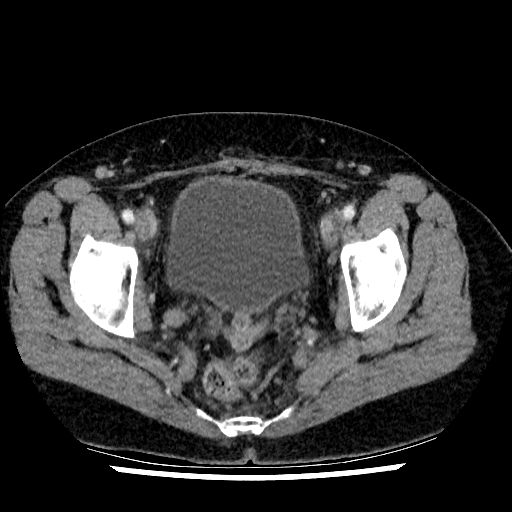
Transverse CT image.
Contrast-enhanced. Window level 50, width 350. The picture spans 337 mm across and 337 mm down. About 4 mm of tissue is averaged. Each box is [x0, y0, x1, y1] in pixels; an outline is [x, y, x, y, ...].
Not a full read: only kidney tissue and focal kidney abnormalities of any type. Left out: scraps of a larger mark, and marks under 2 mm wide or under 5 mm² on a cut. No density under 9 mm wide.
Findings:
The slice lies below the level of the kidneys, by roughly 15 cm; no kidney tissue is cut.